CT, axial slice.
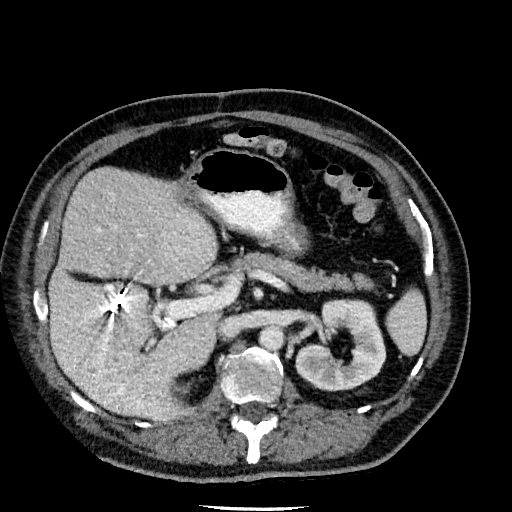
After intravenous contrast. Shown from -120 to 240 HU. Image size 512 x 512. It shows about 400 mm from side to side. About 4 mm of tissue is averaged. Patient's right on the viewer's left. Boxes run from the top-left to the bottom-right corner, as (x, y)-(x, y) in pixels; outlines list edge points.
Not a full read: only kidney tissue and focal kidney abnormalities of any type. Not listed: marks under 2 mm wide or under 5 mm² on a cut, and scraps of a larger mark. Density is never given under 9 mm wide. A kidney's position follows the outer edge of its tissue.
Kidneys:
The right kidney is absent. Left kidney tissue: outline (342, 301) (363, 302) (372, 307) (374, 311) (376, 324) (382, 337) (385, 350) (385, 360) (376, 375) (357, 386) (347, 389) (323, 389) (313, 385) (300, 374) (296, 366) (296, 359) (298, 353) (302, 349) (305, 349) (310, 345) (319, 345) (330, 351) (331, 358) (333, 361) (339, 361) (344, 366) (347, 366) (352, 362) (354, 357) (353, 351) (357, 344) (352, 332) (345, 325) (328, 326) (325, 323) (323, 317) (323, 308) (327, 302).
No lesion is recorded in the left kidney on this cut.